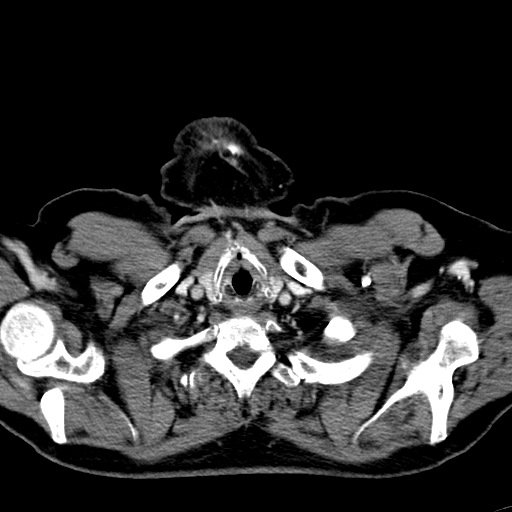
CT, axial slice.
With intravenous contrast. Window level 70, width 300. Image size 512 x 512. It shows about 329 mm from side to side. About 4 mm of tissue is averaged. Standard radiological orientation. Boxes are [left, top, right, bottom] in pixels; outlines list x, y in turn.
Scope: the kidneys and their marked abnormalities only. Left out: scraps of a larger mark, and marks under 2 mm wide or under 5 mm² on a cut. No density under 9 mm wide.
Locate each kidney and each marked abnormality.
This slice is roughly 23 cm above the level of the kidneys and shows no kidney.